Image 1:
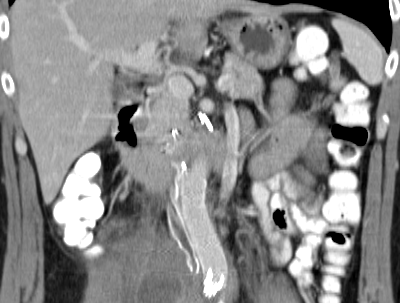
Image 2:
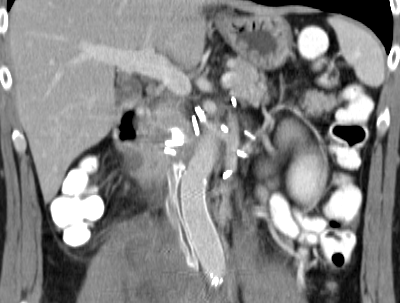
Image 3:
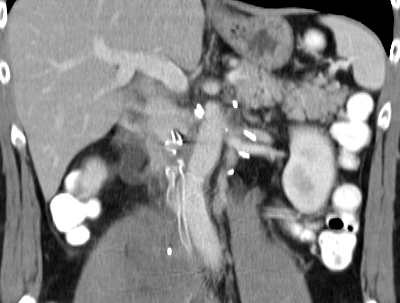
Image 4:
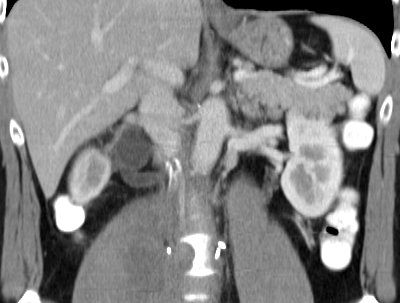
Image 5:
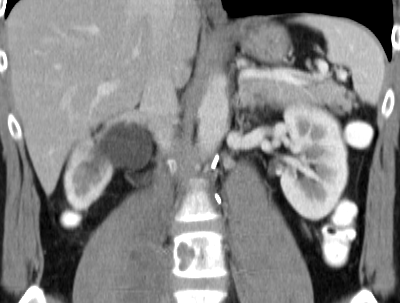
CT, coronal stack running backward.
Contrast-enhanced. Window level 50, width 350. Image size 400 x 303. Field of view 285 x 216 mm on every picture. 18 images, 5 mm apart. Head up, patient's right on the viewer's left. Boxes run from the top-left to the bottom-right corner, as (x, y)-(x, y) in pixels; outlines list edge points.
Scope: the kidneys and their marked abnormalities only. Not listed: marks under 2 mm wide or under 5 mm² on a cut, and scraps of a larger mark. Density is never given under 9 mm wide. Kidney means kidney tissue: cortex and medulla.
The left kidney comes into view on image 2. Right kidney: first seen on image 3. Images 1 to 5: no focal abnormality recorded.
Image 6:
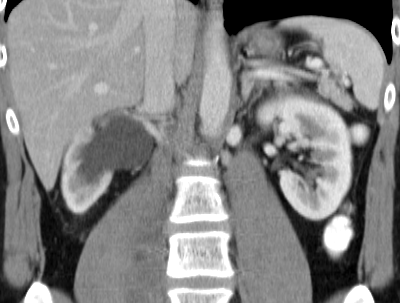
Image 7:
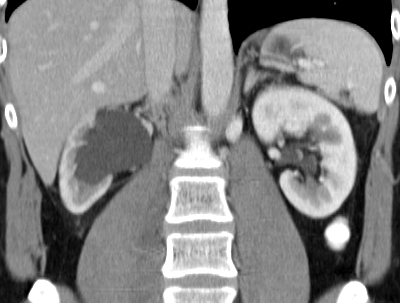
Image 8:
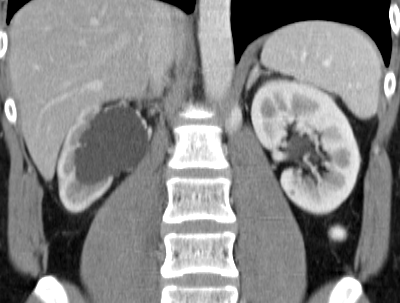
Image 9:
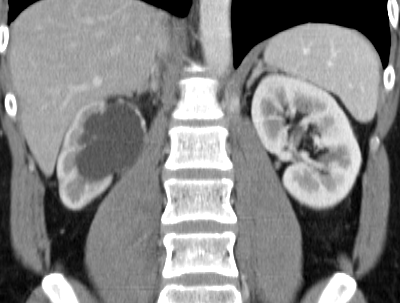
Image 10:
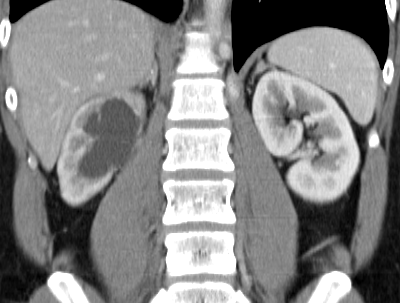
On image 10, right kidney (55, 88)-(147, 208) and left kidney (250, 68)-(362, 204). Images 6 to 10: no focal abnormality recorded.
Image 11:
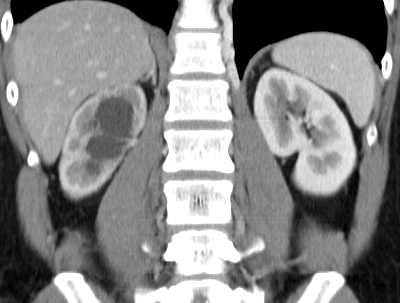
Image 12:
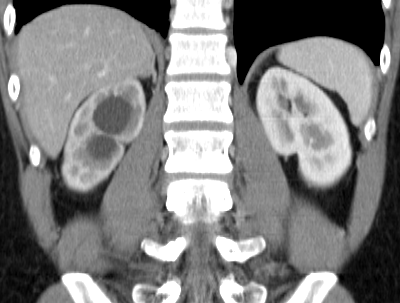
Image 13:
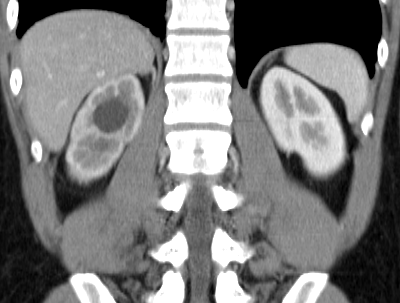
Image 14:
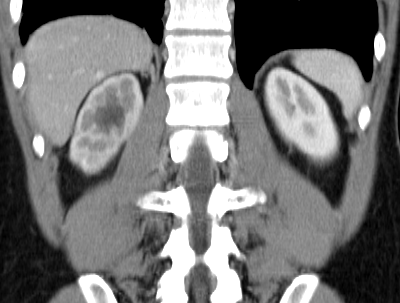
Image 13: right kidney (64, 72)-(146, 184) and left kidney (259, 63)-(347, 178). No focal abnormality is marked on images 11 to 14.
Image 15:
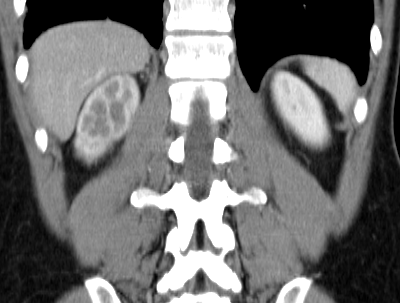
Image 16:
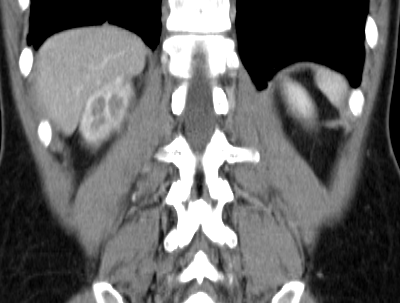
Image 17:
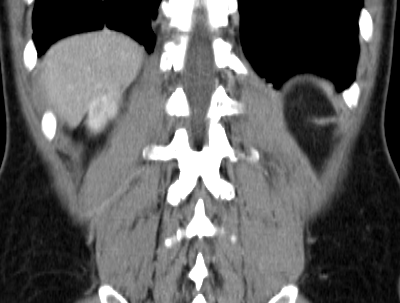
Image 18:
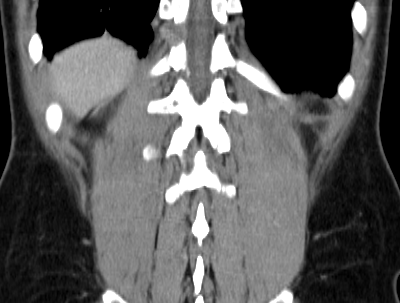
Images 15 to 18: no focal abnormality recorded. The left kidney ends on image 16. The right kidney ends on image 17.
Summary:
Right kidney: about 11.5 cm long, about 110 mL of kidney tissue, no marked focal abnormalities.
Left kidney: about 12 cm long, about 210 mL of kidney tissue, no marked focal abnormalities.